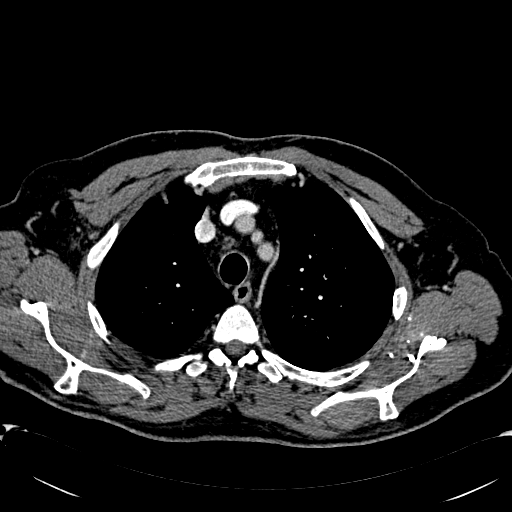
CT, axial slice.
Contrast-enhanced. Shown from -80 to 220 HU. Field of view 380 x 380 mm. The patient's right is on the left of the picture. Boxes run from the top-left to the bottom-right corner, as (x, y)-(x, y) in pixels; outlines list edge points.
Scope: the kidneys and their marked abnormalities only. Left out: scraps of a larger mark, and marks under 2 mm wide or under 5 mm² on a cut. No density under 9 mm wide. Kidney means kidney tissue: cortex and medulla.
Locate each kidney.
No kidney is on this slice, which lies roughly 24 cm above the level of the kidney.
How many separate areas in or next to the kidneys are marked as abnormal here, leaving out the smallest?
None.